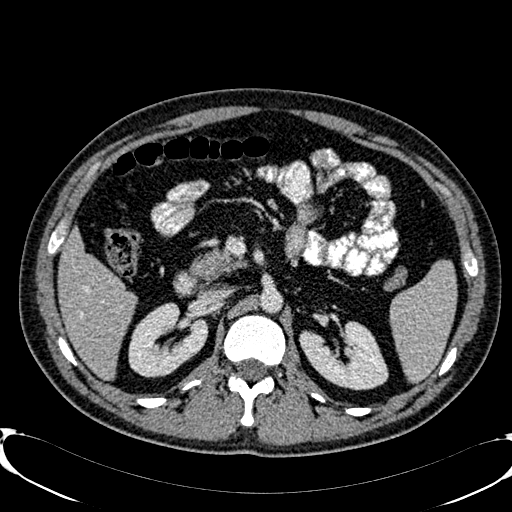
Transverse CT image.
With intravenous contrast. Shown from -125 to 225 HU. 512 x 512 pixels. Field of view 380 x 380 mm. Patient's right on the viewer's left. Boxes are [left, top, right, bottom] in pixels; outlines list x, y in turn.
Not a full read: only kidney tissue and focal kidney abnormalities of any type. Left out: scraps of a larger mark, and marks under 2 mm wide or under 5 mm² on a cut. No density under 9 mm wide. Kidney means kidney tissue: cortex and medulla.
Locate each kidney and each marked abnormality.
Right kidney [127, 302, 210, 379], cut through its middle third. The left renal parenchyma is at [298, 320, 390, 391], cut through its middle third.
No lesion is recorded in either kidney on this cut.